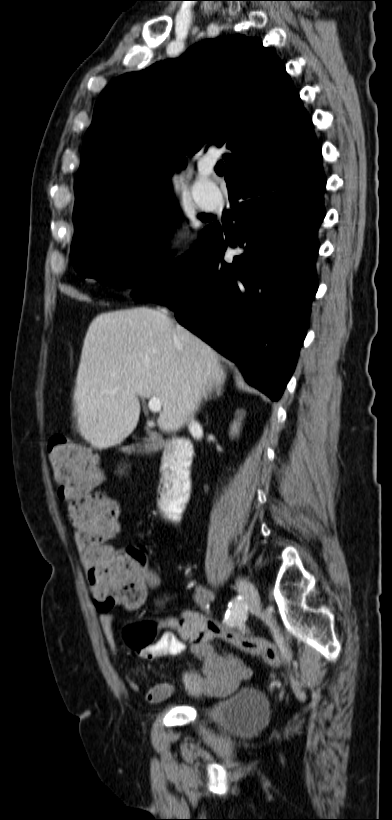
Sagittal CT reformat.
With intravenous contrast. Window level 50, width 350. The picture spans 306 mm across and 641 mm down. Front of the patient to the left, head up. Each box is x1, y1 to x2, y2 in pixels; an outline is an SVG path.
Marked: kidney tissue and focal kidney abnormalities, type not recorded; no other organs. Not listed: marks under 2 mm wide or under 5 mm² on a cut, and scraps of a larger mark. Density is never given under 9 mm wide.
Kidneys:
The right renal parenchyma is at x1=230 y1=418 x2=242 y2=437.
8 by 8 mm lesion of the right kidney, upper pole, at x1=234 y1=408 x2=246 y2=421.